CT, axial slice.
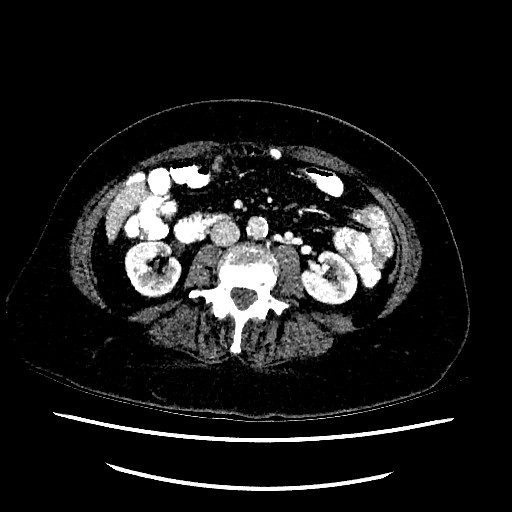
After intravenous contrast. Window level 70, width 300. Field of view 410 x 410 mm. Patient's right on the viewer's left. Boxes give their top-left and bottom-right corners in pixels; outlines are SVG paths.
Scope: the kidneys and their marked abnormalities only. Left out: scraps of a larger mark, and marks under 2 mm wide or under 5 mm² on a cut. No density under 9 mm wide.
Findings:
Right kidney x1=123 y1=239 x2=183 y2=299. Left kidney tissue: x1=300 y1=251 x2=359 y2=306, cut through its lower third.
No focal abnormality is marked in either kidney on this image.